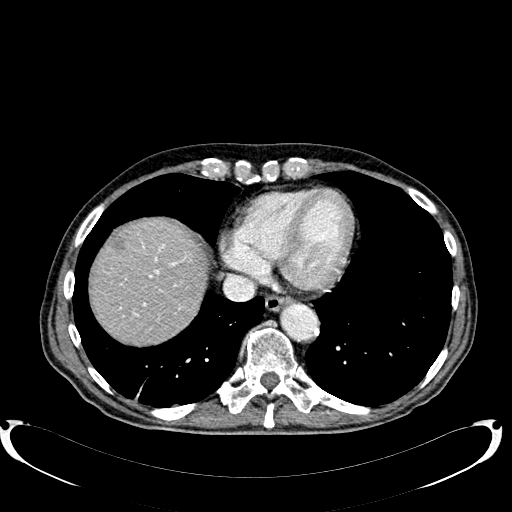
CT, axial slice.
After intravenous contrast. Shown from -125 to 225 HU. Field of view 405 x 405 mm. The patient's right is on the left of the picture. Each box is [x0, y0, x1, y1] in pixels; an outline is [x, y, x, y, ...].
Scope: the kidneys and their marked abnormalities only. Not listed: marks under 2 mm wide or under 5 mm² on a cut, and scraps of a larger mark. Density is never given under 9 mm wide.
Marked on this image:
The slice lies above the level of the kidney, by about 9 cm; no kidney tissue is cut.